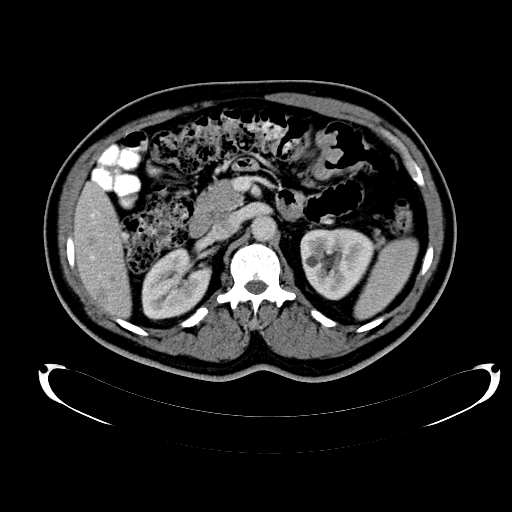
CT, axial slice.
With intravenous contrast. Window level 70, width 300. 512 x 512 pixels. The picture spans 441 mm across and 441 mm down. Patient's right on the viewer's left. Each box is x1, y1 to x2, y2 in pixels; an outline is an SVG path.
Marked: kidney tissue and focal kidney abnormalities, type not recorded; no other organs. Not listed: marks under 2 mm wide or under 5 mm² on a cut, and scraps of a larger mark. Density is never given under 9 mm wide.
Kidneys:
Right kidney tissue: outline M181 248L182 250L187 251L189 257L188 272L186 271L183 274L181 281L183 282L186 280L190 274L199 271L200 269L207 266L211 269L210 281L207 290L205 291L201 300L193 310L182 313L185 315H179L176 317L163 319H154L147 317L145 315L143 308V284L145 277L147 273L150 271L151 267L157 261L162 259L168 253L175 250H179Z; the slice crosses its interpolar region. Left kidney tissue: outline M339 230L354 231L364 235L371 242L373 253L364 273L351 290L342 298L332 299L319 293L312 287L307 279L302 262V254L300 251V246L303 237L310 231Z, at the level of its upper pole.
Focal abnormality of the left kidney, medial part, 1.2 x 1.0 cm, at x1=304 y1=254 x2=320 y2=268; about 15 HU inside, close to water in density.
The right kidney shows no marked focal abnormality here.